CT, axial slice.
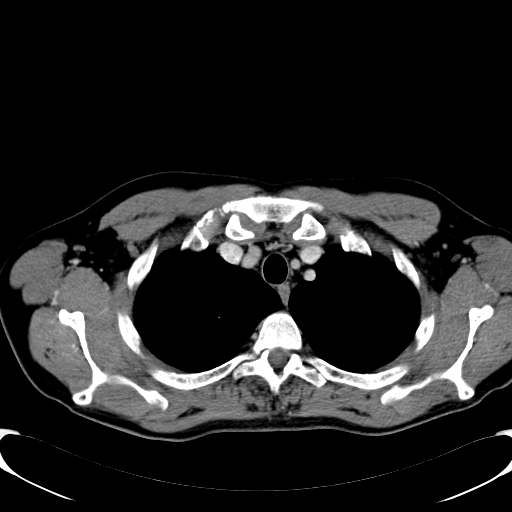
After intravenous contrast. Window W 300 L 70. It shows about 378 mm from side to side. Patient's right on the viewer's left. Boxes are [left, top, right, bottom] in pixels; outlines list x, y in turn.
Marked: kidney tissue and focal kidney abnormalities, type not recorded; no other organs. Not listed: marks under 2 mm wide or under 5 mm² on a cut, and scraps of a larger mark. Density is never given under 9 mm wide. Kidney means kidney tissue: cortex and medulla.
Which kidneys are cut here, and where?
No kidney is on this slice, which lies about 25 cm above the level of the kidney.
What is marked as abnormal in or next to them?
None.